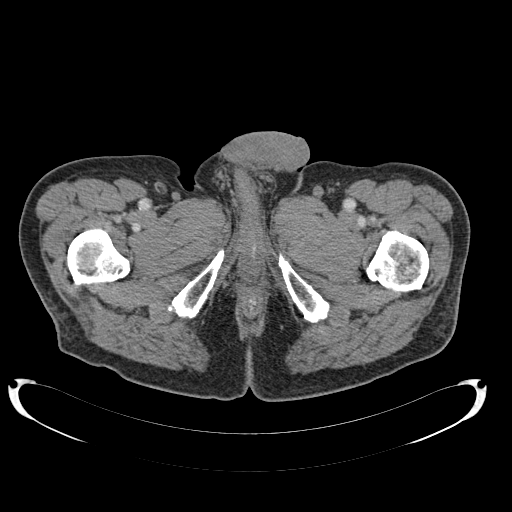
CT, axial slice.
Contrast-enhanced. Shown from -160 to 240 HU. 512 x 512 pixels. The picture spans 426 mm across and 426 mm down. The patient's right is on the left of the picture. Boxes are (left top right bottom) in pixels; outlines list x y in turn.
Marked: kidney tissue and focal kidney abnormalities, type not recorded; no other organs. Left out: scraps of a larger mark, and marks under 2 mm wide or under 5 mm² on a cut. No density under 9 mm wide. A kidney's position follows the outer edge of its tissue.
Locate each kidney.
No kidney is on this slice, which lies roughly 23 cm below the level of the kidneys.
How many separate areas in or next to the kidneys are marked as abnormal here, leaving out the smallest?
None.